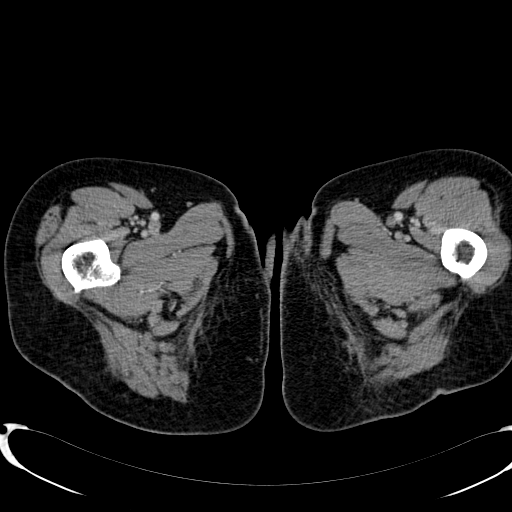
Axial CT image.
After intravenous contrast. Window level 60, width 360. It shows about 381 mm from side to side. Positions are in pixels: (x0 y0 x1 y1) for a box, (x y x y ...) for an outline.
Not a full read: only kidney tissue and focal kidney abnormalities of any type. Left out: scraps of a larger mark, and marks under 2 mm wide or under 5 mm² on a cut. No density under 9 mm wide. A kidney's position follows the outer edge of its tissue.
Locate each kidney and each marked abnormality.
This slice is about 24 cm below the level of the kidneys and shows no kidney.